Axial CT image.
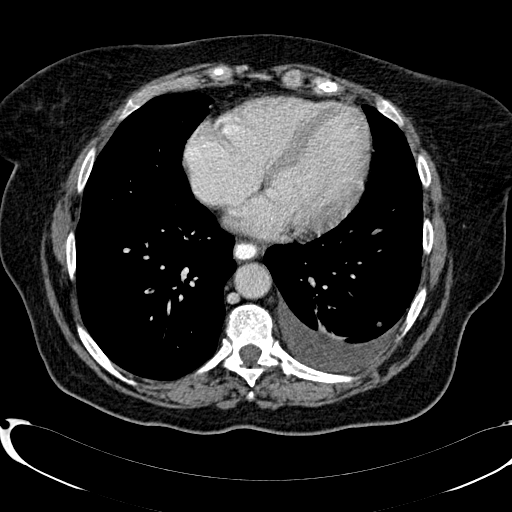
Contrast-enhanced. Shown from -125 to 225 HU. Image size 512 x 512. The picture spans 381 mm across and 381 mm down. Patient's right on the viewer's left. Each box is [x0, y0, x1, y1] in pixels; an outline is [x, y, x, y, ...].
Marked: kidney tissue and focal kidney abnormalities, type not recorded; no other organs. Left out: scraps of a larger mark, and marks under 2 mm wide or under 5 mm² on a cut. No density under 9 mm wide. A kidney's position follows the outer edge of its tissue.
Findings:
The slice lies above the level of the kidneys, by about 7 cm; no kidney tissue is cut.